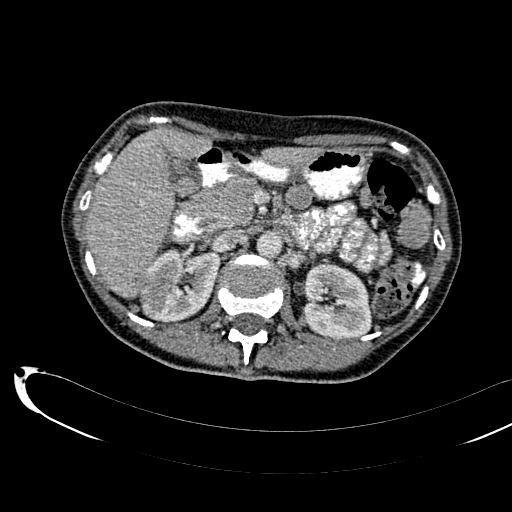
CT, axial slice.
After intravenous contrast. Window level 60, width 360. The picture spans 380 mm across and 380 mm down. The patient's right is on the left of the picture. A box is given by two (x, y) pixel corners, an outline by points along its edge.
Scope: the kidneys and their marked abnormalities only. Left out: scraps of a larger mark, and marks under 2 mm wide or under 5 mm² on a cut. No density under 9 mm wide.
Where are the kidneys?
Right kidney tissue: outline (168, 251) (178, 252) (179, 255) (182, 257) (185, 256) (186, 272) (187, 257) (196, 257) (213, 253) (220, 257) (220, 267) (218, 268) (216, 280) (214, 281) (212, 292) (210, 293) (209, 299) (197, 313) (189, 318) (180, 319) (179, 321) (158, 321) (151, 319) (144, 313) (143, 306) (141, 305) (141, 291) (161, 291) (173, 289) (167, 286) (170, 282) (170, 281) (166, 278) (166, 276) (147, 274) (145, 278) (141, 278) (144, 271) (154, 262) (156, 257). Left kidney (303, 263)-(374, 340).
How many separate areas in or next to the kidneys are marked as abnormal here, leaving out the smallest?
One.
- Lesion of the right kidney, lateral part, 25 mm, outline (146, 274) (167, 276) (167, 277) (170, 280) (170, 283) (166, 285) (173, 290) (140, 291) (141, 288) (144, 287) (142, 287) (142, 283) (140, 280) (145, 280) (147, 279) (145, 278); about 70 HU inside.
The left kidney shows no marked lesion here.